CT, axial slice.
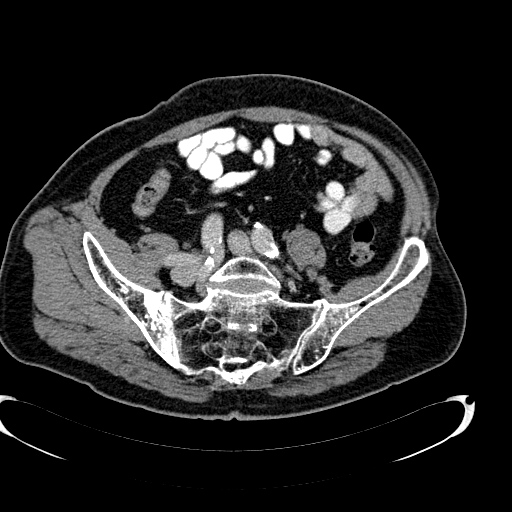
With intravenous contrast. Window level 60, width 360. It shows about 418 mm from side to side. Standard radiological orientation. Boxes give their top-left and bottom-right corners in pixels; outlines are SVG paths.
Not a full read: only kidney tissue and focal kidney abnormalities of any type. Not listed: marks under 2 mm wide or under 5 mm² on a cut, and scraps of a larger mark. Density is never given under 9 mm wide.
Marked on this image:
The slice lies below the level of the kidneys, by roughly 7 cm; no kidney tissue is cut.